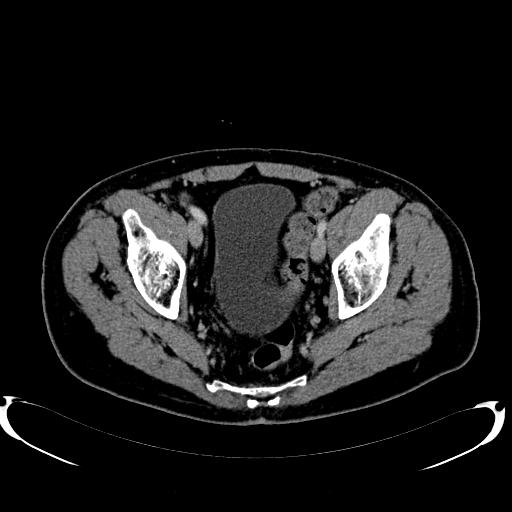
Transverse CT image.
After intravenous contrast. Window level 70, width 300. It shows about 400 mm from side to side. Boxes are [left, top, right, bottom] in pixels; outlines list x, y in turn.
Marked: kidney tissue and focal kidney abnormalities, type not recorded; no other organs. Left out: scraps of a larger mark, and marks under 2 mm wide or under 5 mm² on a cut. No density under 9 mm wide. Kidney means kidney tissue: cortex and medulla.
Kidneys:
The slice lies below the level of the kidneys, by about 13 cm; no kidney tissue is cut.